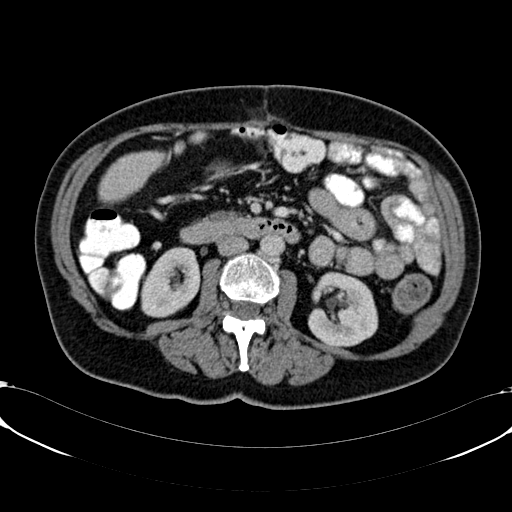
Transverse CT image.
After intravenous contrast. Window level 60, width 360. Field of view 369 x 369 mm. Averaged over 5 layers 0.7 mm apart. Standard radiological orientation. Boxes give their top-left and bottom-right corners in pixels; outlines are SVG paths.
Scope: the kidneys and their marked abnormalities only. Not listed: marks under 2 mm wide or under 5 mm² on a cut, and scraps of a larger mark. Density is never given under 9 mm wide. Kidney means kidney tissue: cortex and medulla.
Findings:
Right kidney tissue: x1=139 y1=246 x2=202 y2=320. Left kidney x1=306 y1=271 x2=380 y2=349.
No focal abnormality is marked in either kidney on this image.